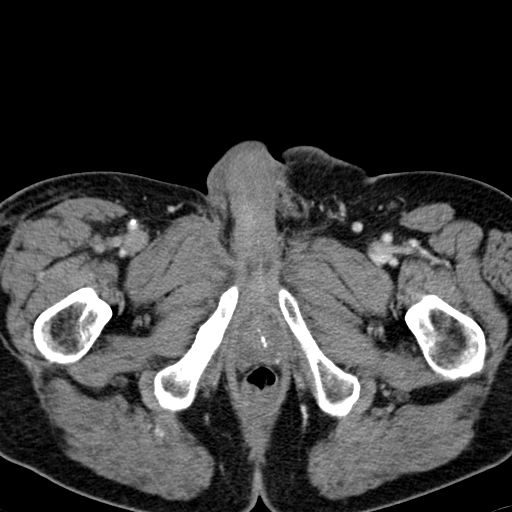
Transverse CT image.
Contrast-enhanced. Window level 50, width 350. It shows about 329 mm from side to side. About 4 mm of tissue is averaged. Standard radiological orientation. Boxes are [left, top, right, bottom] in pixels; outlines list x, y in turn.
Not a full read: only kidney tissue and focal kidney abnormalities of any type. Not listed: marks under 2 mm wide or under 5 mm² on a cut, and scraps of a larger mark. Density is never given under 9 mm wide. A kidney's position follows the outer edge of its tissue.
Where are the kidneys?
The slice lies below the level of the kidneys, by roughly 20 cm; no kidney tissue is cut.
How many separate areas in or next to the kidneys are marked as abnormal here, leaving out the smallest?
None.